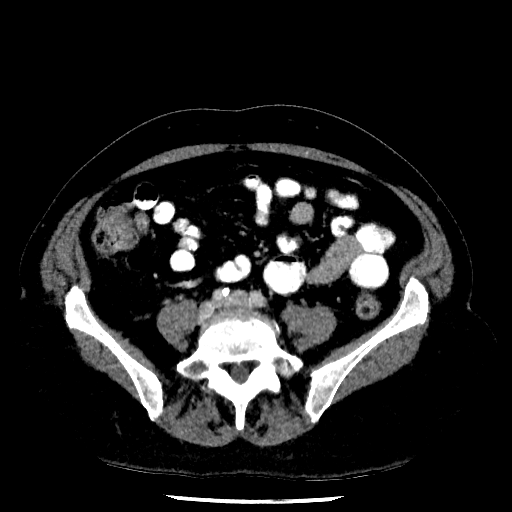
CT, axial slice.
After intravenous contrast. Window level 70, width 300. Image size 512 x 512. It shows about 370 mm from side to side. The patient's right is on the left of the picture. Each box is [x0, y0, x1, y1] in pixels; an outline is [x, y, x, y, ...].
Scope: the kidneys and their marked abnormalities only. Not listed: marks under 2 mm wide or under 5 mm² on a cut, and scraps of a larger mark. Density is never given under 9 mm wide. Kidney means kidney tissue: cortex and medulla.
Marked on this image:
The slice lies below the level of the kidneys, by less than 3 cm; no kidney tissue is cut.